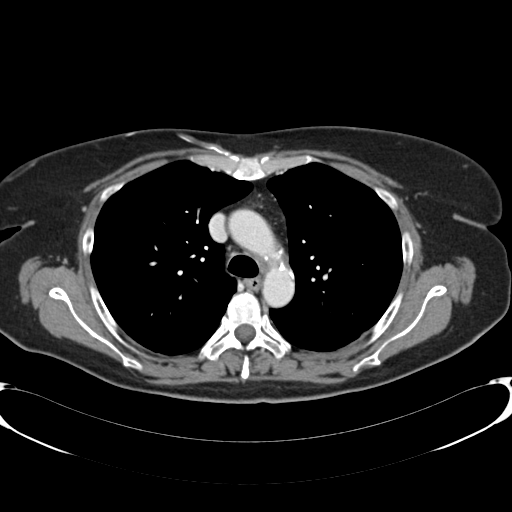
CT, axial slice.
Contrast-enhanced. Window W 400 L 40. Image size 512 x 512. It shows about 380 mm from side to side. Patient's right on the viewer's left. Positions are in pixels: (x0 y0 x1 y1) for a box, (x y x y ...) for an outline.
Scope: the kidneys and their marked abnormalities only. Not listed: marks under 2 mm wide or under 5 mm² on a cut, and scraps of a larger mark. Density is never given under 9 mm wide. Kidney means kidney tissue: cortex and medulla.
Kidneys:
No kidney is on this slice, which lies roughly 19 cm above the level of the kidney.